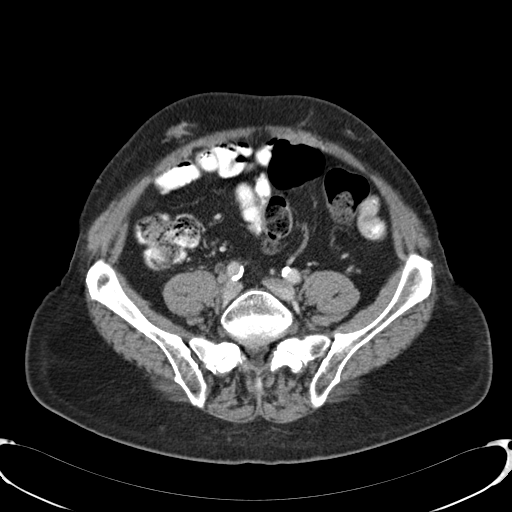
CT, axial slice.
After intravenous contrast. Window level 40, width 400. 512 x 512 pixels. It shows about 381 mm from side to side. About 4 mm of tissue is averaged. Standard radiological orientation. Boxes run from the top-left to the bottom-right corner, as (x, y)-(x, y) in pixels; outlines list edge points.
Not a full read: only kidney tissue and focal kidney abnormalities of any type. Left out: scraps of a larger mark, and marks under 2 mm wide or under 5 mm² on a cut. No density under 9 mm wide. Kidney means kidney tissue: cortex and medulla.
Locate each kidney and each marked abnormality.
No kidney is on this slice, which lies about 6 cm below the level of the kidneys.